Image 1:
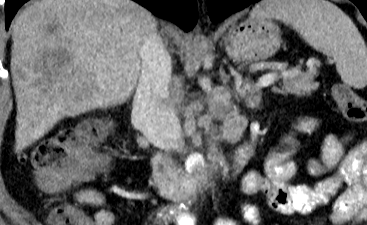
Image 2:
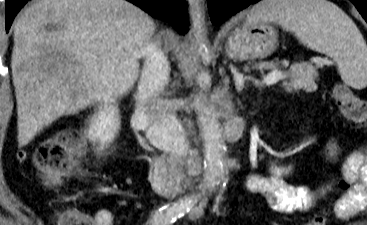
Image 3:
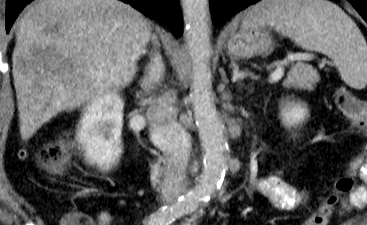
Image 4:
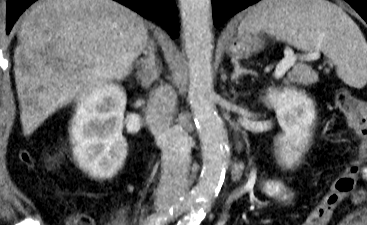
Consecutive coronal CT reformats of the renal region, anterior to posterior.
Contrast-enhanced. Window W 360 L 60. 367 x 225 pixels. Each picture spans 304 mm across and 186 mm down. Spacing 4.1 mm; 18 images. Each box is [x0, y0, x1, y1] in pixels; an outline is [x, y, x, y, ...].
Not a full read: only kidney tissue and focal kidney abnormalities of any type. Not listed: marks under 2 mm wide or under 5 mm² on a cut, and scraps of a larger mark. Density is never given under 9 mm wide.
Right kidney: first seen on image 2. The left kidney comes into view on image 3. On image 3, right kidney [77, 90, 124, 171] and left kidney [280, 101, 309, 130]. Images 1 to 4: no abnormality recorded.
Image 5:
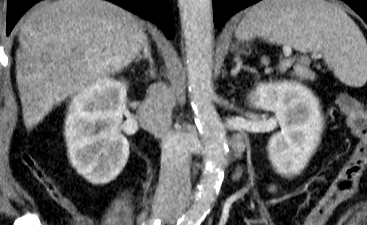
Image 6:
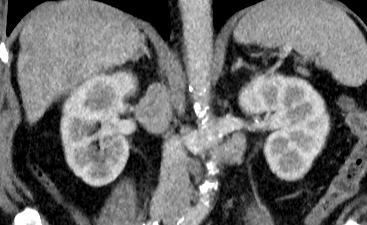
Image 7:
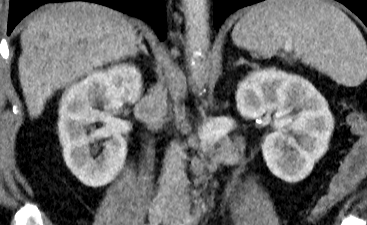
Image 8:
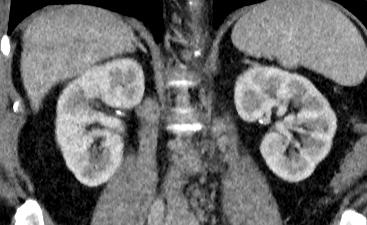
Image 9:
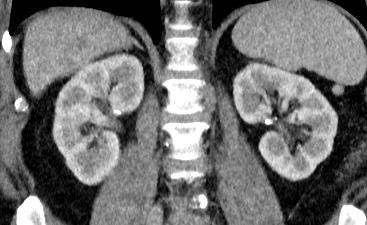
Image 8: right kidney [54, 57, 146, 189] and left kidney [232, 63, 339, 185]. No abnormality is marked on images 5 to 9.
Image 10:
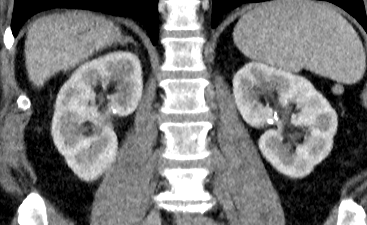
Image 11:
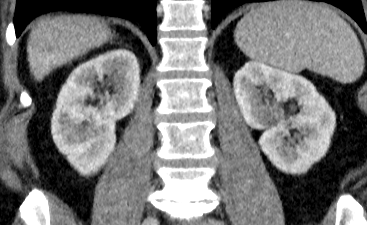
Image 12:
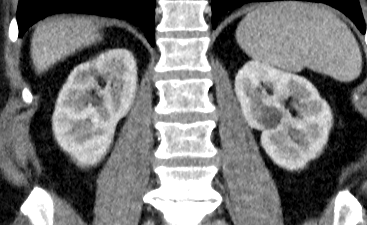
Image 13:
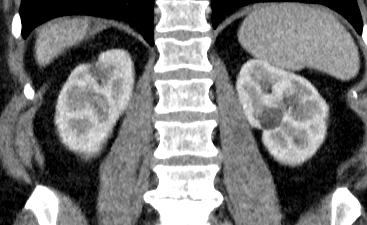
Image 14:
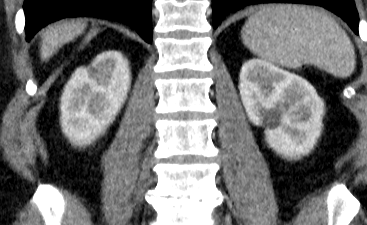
Image 11: right kidney [49, 46, 142, 177] and left kidney [231, 59, 339, 177]. An abnormality on the left continues beyond image 14.
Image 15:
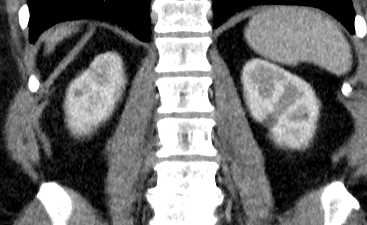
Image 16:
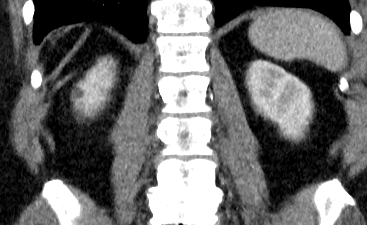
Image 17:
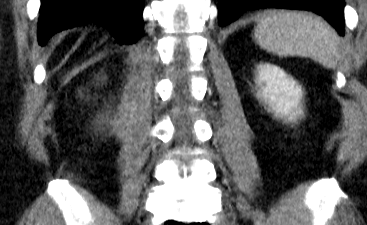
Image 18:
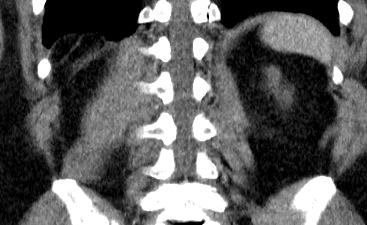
Abnormality of the left kidney, posteromedial middle third, 22 by 18 mm, on images 11 to 15, widest on image 13 at [257, 107, 283, 131]; attenuation near 15 HU, hypodense to the adjacent parenchyma (110 HU). Abnormality of the right kidney, posterolateral part, at the junction of the middle third and upper third, 10 by 9 mm, seen from image 15 to 16; on image 16 it is at [71, 86, 85, 100]; average density 20 HU, near water density. Right kidney: last seen on image 16. Left kidney: last seen on image 17.
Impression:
The right kidney measures about 12 cm from pole to pole (tissue volume about 210 mL), with one marked abnormality.
Left kidney: about 11 cm long, about 210 mL of kidney tissue, one marked abnormality.